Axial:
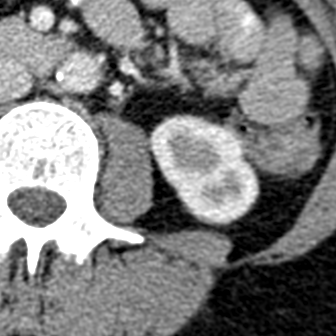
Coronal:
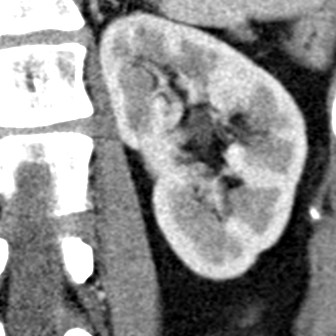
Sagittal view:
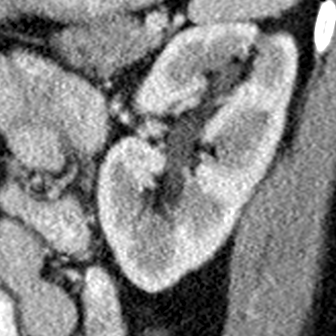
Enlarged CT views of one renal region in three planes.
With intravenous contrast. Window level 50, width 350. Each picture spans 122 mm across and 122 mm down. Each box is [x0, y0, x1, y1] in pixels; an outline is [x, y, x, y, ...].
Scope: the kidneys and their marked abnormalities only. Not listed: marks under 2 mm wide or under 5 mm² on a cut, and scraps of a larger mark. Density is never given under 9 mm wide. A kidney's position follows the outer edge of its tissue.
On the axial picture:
Left kidney [150, 114, 259, 222], at the level of its lower pole.
No focal abnormality is marked in the left kidney on this image.
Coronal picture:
Left kidney tissue: [97, 13, 309, 281].
No focal abnormality is recorded in the left kidney on this cut.
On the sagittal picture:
Left kidney tissue: [95, 20, 301, 294].
No focal abnormality is recorded in the left kidney on this cut.